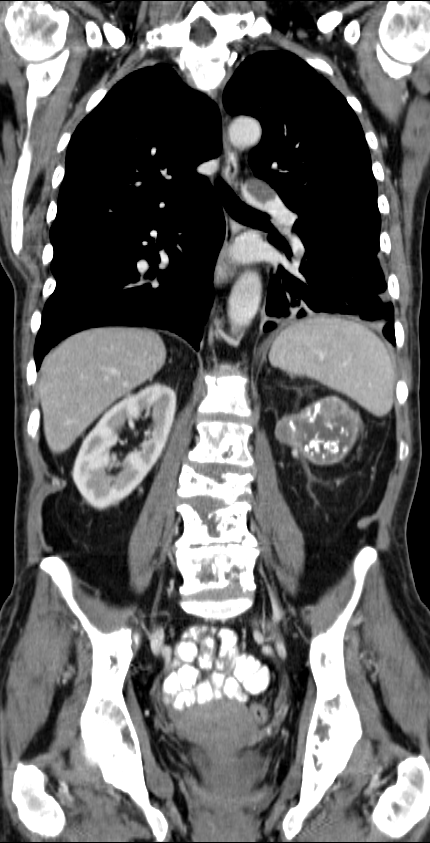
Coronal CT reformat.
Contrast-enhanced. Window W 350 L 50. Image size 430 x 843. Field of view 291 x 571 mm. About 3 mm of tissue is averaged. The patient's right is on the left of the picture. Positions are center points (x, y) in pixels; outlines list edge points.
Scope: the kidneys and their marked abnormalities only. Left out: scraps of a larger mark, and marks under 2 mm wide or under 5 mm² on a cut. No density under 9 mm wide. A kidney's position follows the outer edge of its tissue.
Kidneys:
Right kidney tissue: outline (153, 384) (164, 384) (175, 392) (176, 396) (176, 411) (173, 419) (173, 424) (166, 441) (165, 447) (159, 457) (159, 460) (145, 475) (139, 486) (119, 504) (111, 506) (107, 509) (96, 508) (85, 500) (73, 478) (73, 467) (79, 455) (80, 448) (86, 436) (91, 432) (98, 421) (114, 405) (116, 405) (120, 401) (129, 396) (135, 395) (144, 388). On the left, this cut meets only the lesion; it joins the kidney tissue on other slices.
- 58 mm lesion of the left kidney, outline (331, 397) (336, 397) (344, 401) (350, 409) (358, 414) (359, 418) (357, 422) (358, 431) (355, 437) (354, 444) (352, 448) (345, 454) (339, 462) (329, 464) (312, 462) (299, 454) (291, 445) (281, 442) (275, 436) (276, 427) (282, 421) (284, 416) (296, 416) (301, 411) (307, 409) (308, 406) (312, 405) (317, 401); about 80 HU inside, with spots above 300 HU.
The right kidney shows no marked lesion here.